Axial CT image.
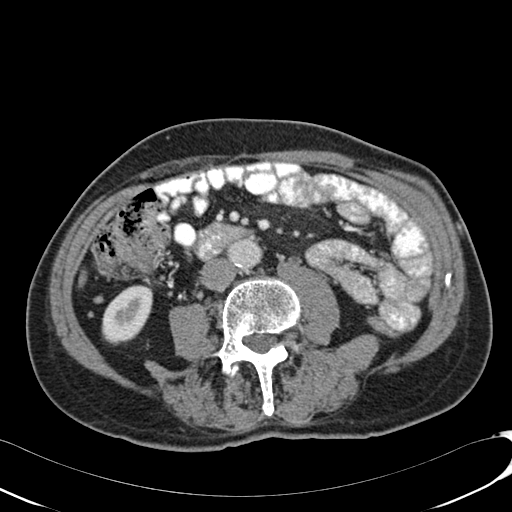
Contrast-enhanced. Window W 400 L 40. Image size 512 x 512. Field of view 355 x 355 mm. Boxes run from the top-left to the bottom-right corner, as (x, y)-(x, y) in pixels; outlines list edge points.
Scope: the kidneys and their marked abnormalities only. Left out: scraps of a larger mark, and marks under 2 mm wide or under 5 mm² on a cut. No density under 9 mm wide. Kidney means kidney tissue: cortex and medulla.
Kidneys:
Right kidney tissue: outline (135, 286) (146, 287) (152, 292) (152, 305) (148, 320) (146, 324) (129, 340) (114, 340) (106, 334) (104, 329) (104, 319) (107, 308) (122, 291); the slice crosses its lower pole. This cut lies at the very end of the left kidney.
No focal abnormality is marked in the right kidney on this image.